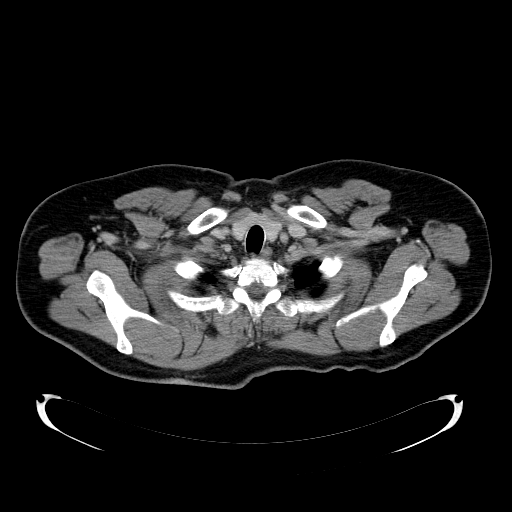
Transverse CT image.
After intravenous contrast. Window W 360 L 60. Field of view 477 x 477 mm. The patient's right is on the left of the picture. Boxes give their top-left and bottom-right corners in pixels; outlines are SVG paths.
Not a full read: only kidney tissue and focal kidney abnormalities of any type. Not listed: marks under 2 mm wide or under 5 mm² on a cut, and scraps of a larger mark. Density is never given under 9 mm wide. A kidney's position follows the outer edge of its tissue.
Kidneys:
The slice lies above the level of the kidneys, by about 24 cm; no kidney tissue is cut.